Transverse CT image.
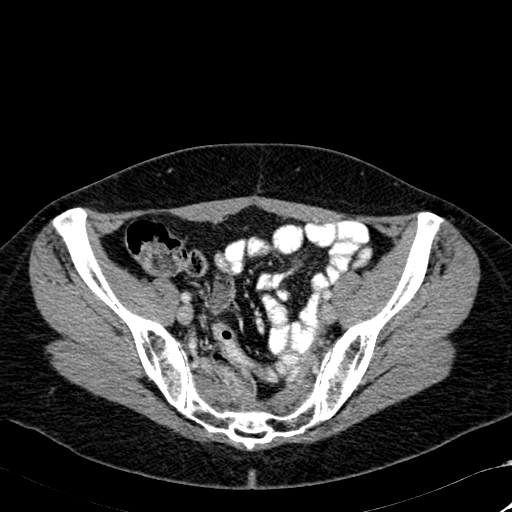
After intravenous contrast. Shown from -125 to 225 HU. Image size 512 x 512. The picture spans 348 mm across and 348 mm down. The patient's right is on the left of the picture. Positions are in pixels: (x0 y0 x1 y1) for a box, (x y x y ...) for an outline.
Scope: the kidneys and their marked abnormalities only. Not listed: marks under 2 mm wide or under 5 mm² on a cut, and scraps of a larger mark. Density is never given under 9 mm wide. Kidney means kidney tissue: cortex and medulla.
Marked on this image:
The slice lies below the level of the kidneys, by about 6 cm; no kidney tissue is cut.